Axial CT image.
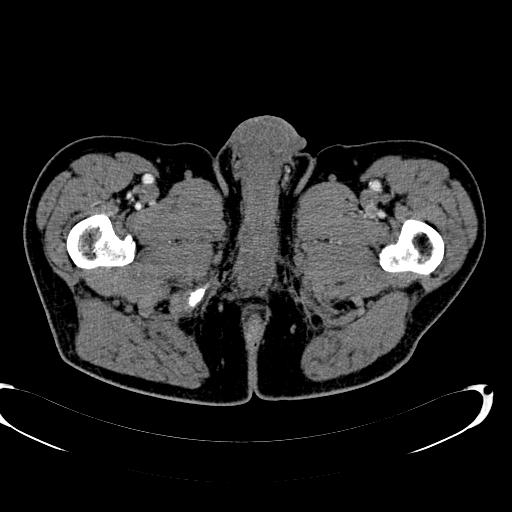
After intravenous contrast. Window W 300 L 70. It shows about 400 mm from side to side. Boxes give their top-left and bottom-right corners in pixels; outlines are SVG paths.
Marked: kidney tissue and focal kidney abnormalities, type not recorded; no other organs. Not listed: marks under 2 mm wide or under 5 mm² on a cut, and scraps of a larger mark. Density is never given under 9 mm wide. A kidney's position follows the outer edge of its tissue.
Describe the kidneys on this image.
This slice is about 24 cm below the level of the kidney and shows no kidney.